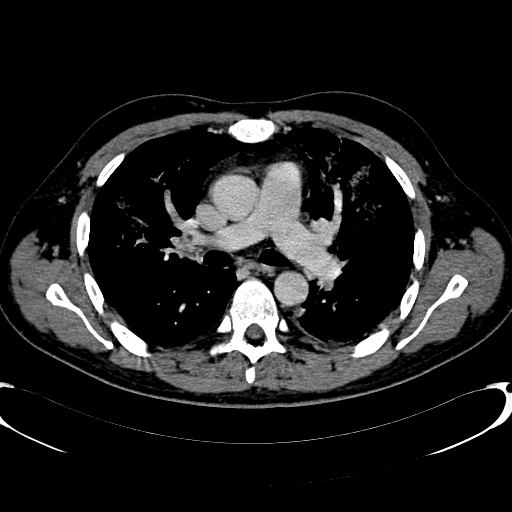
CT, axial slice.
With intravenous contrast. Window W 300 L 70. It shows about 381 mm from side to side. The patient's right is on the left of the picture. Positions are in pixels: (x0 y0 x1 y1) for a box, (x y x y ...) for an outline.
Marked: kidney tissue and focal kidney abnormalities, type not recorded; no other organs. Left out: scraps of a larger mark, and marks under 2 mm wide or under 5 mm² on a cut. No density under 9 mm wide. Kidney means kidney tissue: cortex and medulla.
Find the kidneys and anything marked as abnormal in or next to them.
The slice lies above the level of the kidneys, by about 14 cm; no kidney tissue is cut.